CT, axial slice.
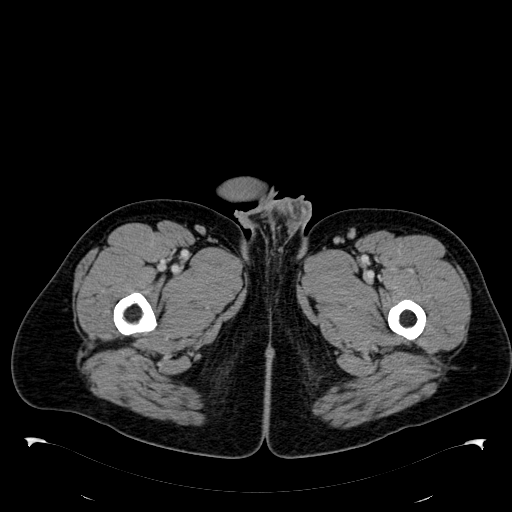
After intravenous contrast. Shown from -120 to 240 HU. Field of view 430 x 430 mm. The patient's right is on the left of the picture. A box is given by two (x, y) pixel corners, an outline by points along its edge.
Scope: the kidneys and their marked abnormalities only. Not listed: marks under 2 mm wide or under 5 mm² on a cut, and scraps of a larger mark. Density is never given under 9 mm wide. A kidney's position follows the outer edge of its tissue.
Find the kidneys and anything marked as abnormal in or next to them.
The slice lies below the level of the kidneys, by about 30 cm; no kidney tissue is cut.